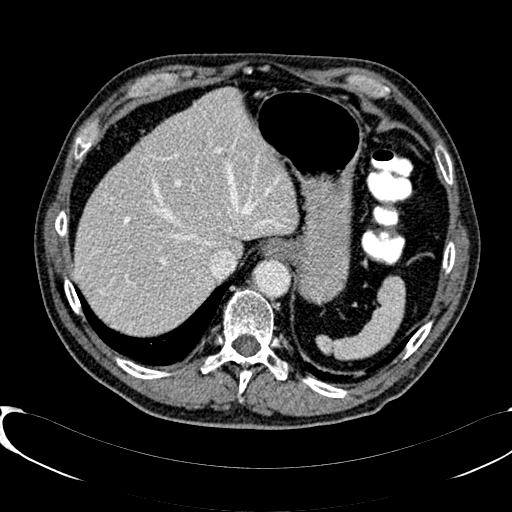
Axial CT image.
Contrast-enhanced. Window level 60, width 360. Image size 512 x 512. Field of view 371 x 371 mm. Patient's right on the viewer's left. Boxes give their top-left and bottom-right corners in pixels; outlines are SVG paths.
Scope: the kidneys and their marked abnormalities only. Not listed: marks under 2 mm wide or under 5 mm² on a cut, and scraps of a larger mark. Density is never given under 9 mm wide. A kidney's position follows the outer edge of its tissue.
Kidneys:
The slice lies above the level of the kidneys, by about 4 cm; no kidney tissue is cut.